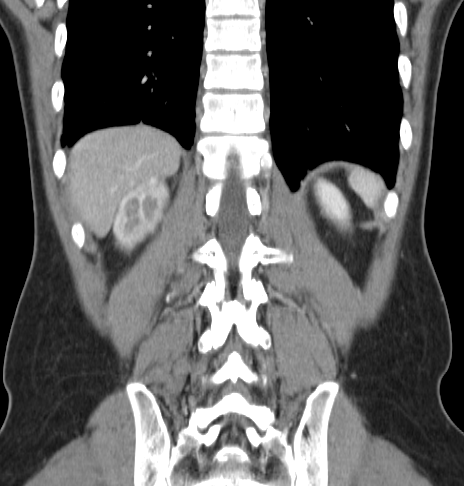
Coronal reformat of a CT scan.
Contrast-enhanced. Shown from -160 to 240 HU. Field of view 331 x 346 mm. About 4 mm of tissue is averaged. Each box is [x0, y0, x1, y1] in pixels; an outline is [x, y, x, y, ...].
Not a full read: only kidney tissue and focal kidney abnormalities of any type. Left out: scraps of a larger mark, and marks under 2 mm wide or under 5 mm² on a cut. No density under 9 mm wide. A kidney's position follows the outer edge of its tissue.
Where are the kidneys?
The right renal parenchyma is at [112, 178, 169, 250]. Left kidney tissue: [313, 176, 352, 224].
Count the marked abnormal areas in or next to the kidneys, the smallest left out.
None.
No focal abnormality is marked in either kidney on this image.